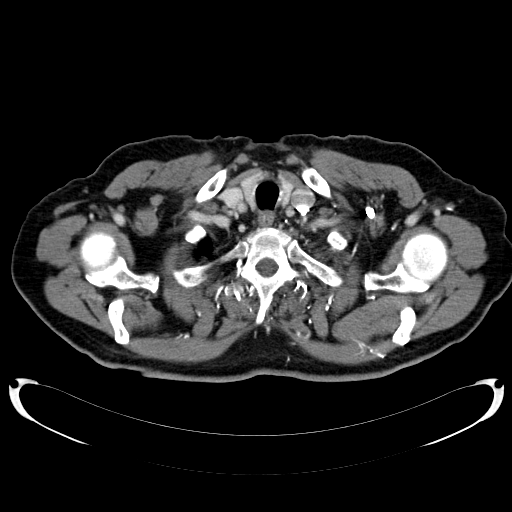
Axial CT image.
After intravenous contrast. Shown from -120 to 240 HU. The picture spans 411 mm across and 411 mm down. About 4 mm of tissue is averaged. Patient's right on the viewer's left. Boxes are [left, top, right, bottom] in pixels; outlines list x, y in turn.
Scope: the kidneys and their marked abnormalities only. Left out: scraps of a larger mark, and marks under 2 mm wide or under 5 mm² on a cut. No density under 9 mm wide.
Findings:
This slice is roughly 26 cm above the level of the kidneys and shows no kidney.